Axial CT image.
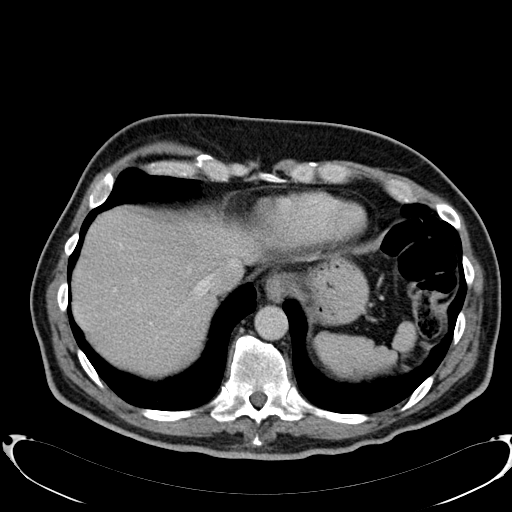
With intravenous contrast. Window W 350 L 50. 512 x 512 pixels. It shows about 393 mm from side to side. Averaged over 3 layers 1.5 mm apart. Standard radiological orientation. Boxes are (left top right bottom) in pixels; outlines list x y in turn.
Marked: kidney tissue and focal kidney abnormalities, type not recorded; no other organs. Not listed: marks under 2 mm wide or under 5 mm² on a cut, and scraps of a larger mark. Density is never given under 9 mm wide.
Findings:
The slice lies above the level of the kidneys, by about 6 cm; no kidney tissue is cut.